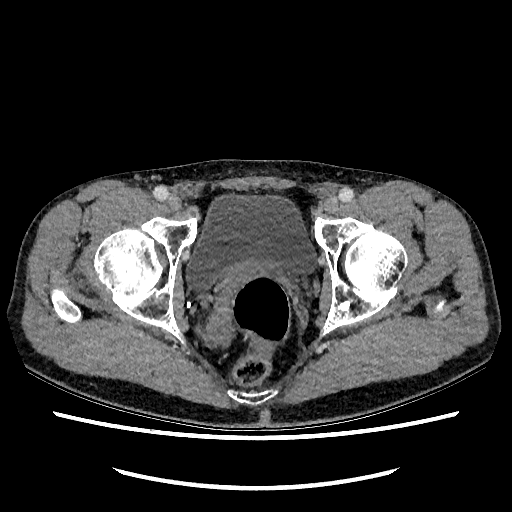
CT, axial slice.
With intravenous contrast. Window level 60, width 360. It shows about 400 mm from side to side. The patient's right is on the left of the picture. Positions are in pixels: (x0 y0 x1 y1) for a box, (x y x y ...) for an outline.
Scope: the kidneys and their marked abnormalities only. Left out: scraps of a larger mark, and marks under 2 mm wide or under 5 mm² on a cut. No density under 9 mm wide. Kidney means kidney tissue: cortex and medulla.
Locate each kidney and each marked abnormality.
This slice is roughly 19 cm below the level of the kidneys and shows no kidney.